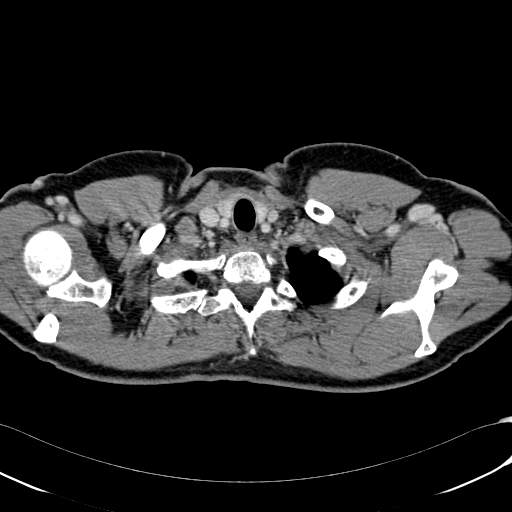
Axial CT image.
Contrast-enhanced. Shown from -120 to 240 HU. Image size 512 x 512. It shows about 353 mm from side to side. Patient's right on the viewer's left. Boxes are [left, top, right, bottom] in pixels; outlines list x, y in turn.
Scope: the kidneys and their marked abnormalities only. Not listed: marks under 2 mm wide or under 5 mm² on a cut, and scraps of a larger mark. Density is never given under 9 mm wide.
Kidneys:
No kidney is on this slice, which lies roughly 26 cm above the level of the kidneys.